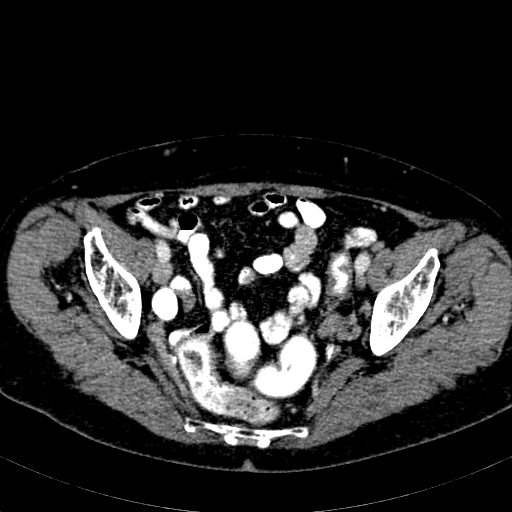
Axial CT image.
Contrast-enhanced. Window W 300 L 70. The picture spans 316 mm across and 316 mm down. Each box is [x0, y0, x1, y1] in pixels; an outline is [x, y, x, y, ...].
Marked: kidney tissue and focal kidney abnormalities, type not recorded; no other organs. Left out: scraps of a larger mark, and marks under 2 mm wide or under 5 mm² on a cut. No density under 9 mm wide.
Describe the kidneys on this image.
The slice lies below the level of the kidneys, by about 13 cm; no kidney tissue is cut.